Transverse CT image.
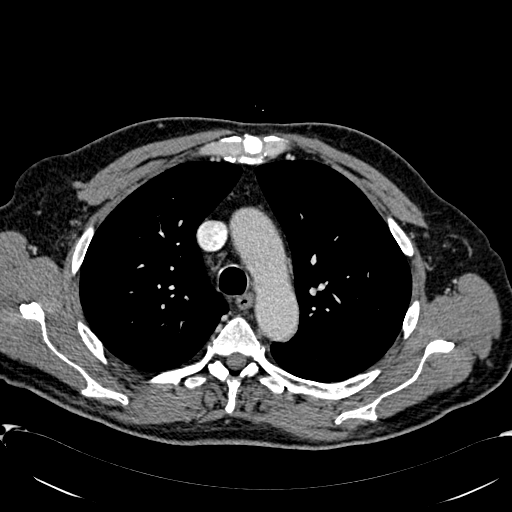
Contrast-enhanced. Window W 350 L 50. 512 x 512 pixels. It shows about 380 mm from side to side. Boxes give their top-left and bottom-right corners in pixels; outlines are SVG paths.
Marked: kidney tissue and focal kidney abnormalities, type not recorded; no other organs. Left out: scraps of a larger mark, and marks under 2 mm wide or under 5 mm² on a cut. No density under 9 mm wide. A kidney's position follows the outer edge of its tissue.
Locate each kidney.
No kidney is on this slice, which lies about 21 cm above the level of the kidney.
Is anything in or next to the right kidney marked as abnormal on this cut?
No.
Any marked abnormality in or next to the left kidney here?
No.